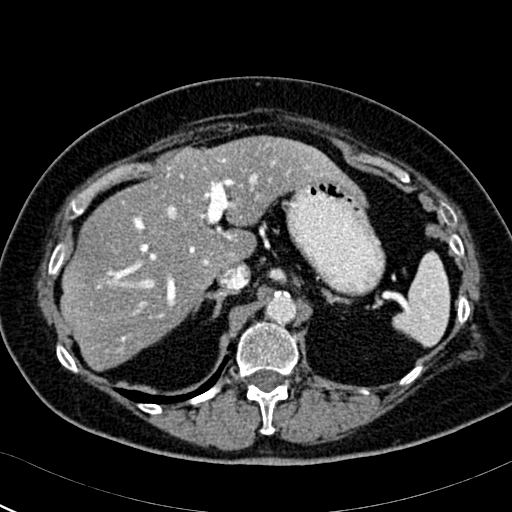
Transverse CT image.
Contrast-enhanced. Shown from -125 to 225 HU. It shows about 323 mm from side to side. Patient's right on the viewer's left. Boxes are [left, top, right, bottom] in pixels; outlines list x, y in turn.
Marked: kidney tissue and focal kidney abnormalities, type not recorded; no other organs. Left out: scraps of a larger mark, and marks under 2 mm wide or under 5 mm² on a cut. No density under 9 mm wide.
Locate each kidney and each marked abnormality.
This slice is less than 3 cm above the level of the kidneys and shows no kidney.